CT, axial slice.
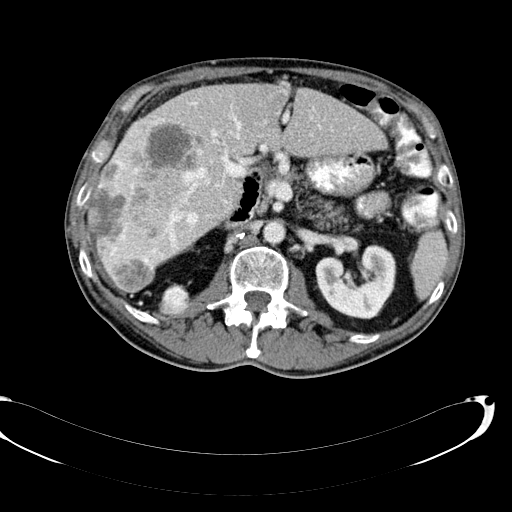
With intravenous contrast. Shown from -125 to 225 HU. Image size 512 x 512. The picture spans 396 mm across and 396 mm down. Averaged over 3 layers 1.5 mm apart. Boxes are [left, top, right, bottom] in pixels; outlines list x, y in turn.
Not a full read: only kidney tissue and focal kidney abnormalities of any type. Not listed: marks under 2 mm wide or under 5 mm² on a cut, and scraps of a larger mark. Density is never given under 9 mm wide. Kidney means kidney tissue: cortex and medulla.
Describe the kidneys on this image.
The right kidney is absent. The left renal parenchyma is at [313, 244, 398, 320].
No lesion is recorded in the left kidney on this cut.